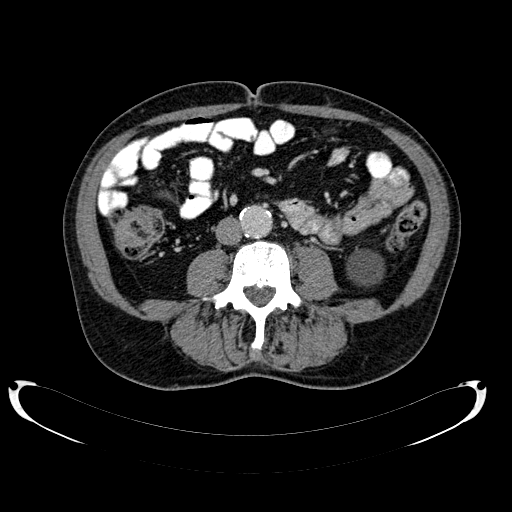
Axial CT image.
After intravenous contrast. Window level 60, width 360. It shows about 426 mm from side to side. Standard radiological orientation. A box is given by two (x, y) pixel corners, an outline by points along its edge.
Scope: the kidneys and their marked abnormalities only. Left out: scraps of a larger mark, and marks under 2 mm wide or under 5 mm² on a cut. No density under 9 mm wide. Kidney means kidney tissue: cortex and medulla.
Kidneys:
The right kidney is not seen on this cut. No left kidney tissue is outlined on this cut, only the lesion.
Lesion of the left kidney, 35 by 34 mm, at (344, 247)-(386, 290); average density 5 HU, close to water in density.